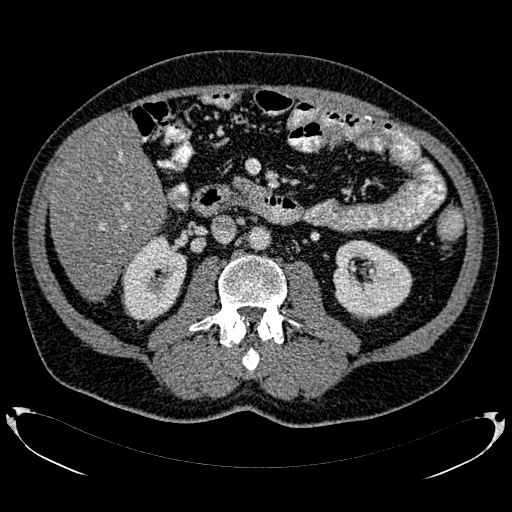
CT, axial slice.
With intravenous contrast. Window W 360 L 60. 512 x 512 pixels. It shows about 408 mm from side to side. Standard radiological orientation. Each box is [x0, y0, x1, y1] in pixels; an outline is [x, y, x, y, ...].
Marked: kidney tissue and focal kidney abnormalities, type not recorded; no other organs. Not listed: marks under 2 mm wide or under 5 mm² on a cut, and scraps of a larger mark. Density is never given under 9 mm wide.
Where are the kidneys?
Right kidney tissue: [121, 234, 189, 321], cut through its upper pole. The left renal parenchyma is at [332, 239, 414, 318].
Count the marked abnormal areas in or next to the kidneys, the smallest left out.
None.
No focal abnormality is marked in either kidney on this image.